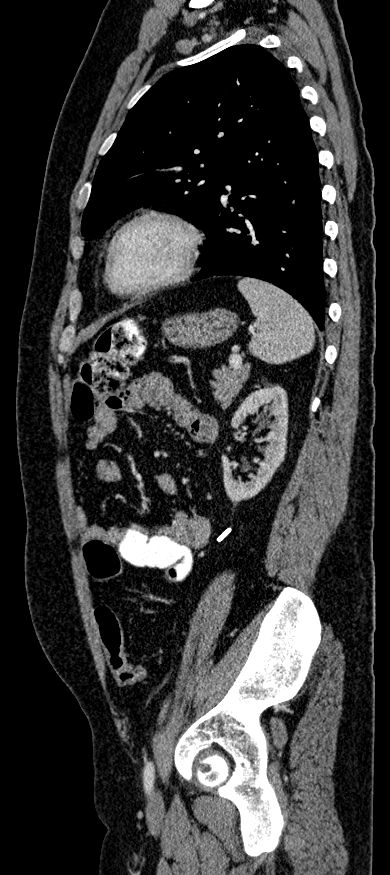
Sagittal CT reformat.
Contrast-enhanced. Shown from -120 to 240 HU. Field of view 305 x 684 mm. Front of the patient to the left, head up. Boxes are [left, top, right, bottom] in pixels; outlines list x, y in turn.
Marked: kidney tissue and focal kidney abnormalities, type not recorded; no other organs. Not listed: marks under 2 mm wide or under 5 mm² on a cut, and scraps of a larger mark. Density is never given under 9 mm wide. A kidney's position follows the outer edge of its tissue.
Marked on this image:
Left kidney tissue: [220, 383, 290, 505].
No abnormality is recorded in the left kidney on this cut.